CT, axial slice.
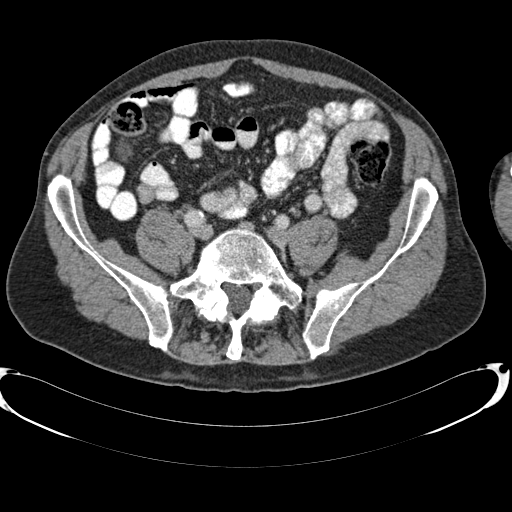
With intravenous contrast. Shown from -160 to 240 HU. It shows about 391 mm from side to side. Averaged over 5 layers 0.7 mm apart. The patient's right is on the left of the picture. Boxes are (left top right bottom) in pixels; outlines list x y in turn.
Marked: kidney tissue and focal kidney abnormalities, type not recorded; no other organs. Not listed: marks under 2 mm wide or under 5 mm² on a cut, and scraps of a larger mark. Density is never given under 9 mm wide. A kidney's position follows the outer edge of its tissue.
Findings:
The slice lies below the level of the kidneys, by roughly 5 cm; no kidney tissue is cut.